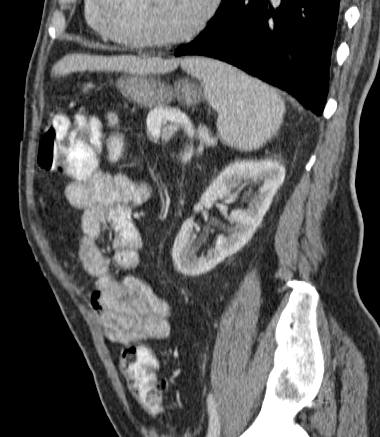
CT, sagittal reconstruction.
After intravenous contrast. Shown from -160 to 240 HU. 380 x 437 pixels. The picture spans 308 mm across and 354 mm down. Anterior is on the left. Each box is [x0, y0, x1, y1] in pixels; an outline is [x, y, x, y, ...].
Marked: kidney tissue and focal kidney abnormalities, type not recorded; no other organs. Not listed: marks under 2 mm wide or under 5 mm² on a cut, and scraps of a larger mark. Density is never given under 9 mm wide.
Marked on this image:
Left kidney [170, 157, 288, 280].
No focal abnormality is marked in the left kidney on this image.